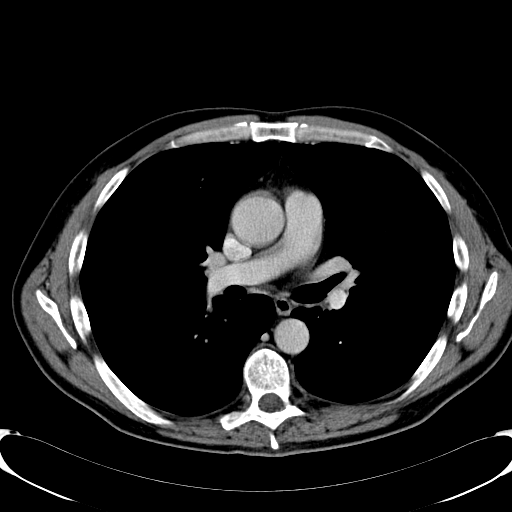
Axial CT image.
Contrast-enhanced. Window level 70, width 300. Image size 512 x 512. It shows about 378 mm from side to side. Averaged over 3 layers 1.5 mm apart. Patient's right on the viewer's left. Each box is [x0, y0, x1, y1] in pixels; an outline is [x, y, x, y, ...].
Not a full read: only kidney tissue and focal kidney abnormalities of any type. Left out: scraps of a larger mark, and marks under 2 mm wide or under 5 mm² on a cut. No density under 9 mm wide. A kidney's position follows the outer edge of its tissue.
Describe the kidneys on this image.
No kidney is on this slice, which lies roughly 16 cm above the level of the kidney.